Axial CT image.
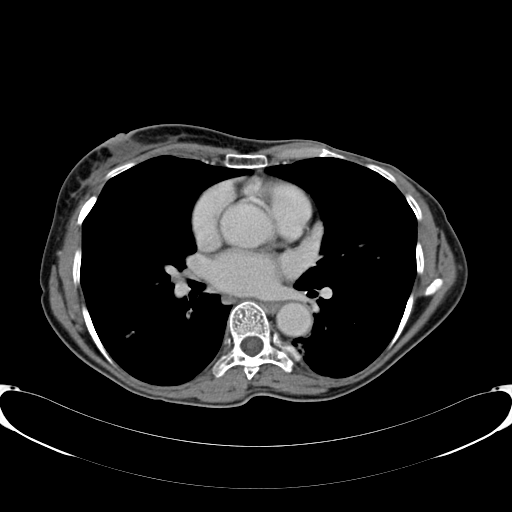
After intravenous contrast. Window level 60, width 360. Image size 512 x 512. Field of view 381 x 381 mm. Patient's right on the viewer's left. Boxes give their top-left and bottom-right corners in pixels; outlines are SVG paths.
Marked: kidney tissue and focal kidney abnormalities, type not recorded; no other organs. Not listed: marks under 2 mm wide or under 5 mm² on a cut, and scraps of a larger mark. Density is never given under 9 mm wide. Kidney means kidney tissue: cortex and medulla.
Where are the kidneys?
The slice lies above the level of the kidneys, by roughly 11 cm; no kidney tissue is cut.
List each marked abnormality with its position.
None.